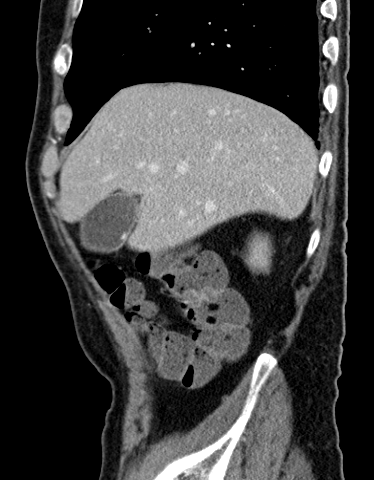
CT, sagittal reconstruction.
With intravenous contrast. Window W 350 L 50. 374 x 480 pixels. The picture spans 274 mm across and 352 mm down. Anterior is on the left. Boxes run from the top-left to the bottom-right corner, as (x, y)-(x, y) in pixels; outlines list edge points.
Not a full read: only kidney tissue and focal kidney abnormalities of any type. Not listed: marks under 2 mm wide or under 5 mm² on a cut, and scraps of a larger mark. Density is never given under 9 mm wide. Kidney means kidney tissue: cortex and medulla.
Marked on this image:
Right kidney (247, 237)-(272, 272).
No focal abnormality is marked in the right kidney on this image.